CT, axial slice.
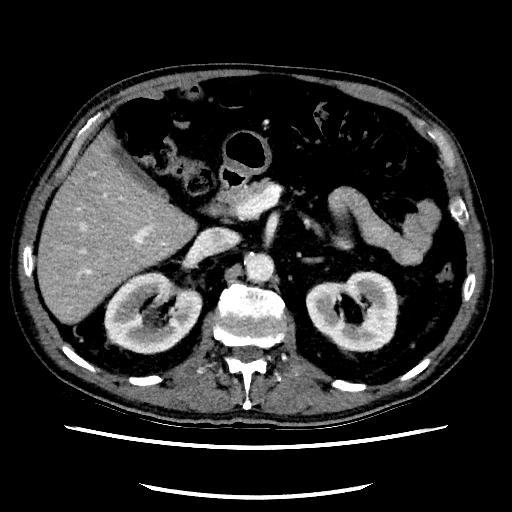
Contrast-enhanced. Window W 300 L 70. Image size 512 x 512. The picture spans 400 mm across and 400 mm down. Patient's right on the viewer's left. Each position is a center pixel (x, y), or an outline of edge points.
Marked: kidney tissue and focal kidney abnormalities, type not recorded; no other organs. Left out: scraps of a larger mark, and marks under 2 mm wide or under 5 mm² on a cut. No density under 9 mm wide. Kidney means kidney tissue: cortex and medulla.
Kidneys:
Right kidney tissue: outline (151, 273) (164, 275) (169, 280) (169, 284) (168, 288) (161, 294) (155, 294) (154, 296) (148, 297) (141, 304) (140, 311) (138, 312) (142, 316) (143, 326) (152, 326) (153, 328) (159, 328) (160, 326) (164, 326) (169, 322) (170, 317) (173, 315) (173, 312) (176, 309) (178, 300) (176, 292) (178, 289) (193, 289) (194, 291) (200, 293) (202, 298) (201, 312) (197, 318) (196, 323) (188, 331) (187, 334) (181, 338) (173, 347) (156, 353) (134, 352) (132, 350) (125, 349) (120, 347) (118, 344) (111, 342) (108, 330) (106, 329) (105, 325) (106, 310) (108, 309) (108, 305) (111, 298) (124, 284) (126, 284) (129, 280) (136, 278) (137, 276); the slice crosses its interpolar region. Left kidney tissue: outline (358, 271) (372, 271) (373, 273) (378, 273) (385, 276) (392, 283) (394, 291) (397, 294) (398, 308) (396, 330) (394, 331) (393, 338) (390, 340) (390, 342) (385, 346) (377, 349) (376, 351) (347, 351) (346, 349) (340, 348) (331, 338) (321, 333) (316, 328) (312, 323) (310, 315) (308, 314) (307, 310) (307, 294) (315, 285) (325, 282) (343, 284) (351, 277) (351, 275) (357, 273).
The right kidney shows no marked focal lesion here.